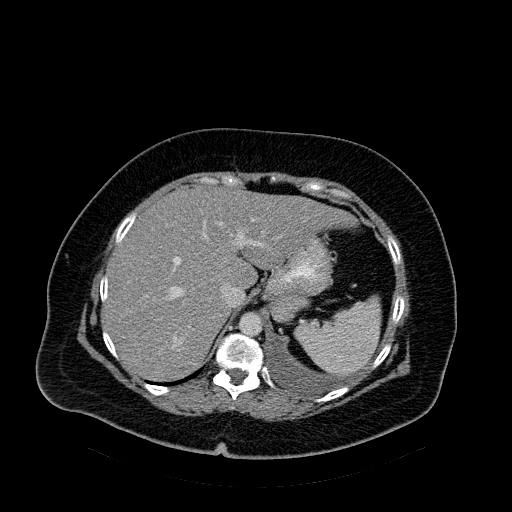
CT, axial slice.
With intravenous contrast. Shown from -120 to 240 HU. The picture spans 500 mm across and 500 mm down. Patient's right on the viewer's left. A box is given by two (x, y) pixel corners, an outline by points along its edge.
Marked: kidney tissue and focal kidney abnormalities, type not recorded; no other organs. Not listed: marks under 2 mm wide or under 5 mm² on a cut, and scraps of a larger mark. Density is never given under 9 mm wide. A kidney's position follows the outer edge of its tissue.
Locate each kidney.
This slice is roughly 3 cm above the level of the kidneys and shows no kidney.
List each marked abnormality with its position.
None.